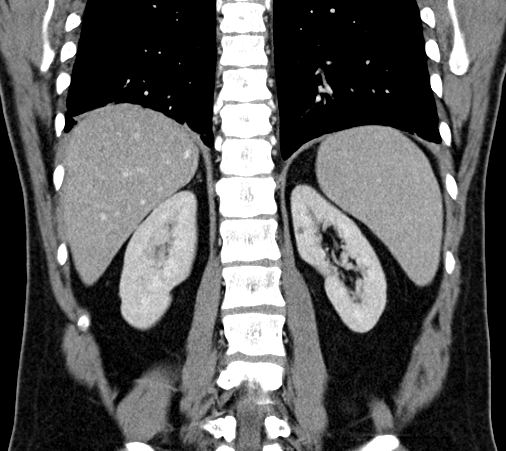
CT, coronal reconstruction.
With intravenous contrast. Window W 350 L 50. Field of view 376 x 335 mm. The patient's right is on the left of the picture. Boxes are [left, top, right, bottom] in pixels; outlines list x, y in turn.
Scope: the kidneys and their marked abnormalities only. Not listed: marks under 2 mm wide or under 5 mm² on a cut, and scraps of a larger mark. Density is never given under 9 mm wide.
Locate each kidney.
Right kidney [117, 188, 198, 331]. The left renal parenchyma is at [289, 183, 389, 335].
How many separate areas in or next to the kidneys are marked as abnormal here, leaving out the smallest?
One.
Abnormality of the left kidney, at [296, 227, 305, 235]; under 5 mm on this cut.
The right kidney shows no marked abnormality here.